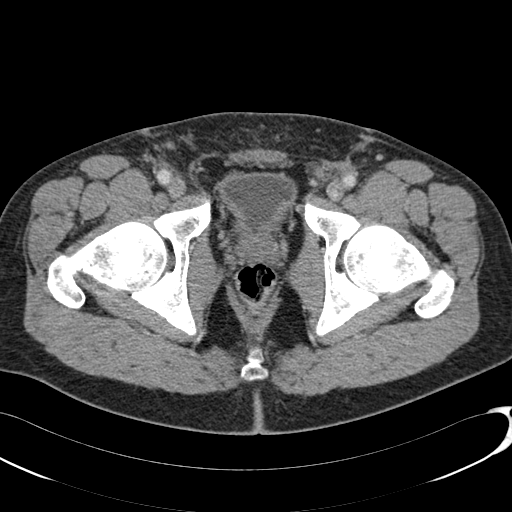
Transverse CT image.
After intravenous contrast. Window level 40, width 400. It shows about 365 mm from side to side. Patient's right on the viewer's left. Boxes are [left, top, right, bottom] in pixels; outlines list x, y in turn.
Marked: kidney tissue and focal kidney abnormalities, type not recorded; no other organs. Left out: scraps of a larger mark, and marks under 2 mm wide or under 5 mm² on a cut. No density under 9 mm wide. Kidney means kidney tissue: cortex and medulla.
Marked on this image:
No kidney is on this slice, which lies roughly 20 cm below the level of the kidneys.